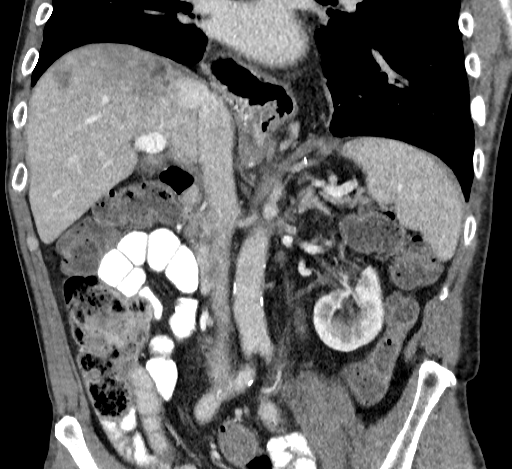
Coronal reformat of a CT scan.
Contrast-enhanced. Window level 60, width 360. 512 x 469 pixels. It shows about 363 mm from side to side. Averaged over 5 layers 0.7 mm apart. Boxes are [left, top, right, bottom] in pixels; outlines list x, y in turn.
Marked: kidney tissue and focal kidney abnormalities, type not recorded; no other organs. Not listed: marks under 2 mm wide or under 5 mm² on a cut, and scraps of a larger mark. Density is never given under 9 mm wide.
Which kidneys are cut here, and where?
No right kidney on this image. Left kidney [311, 266, 386, 354].
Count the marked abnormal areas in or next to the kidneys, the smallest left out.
None.
No lesion is recorded in the left kidney on this cut.